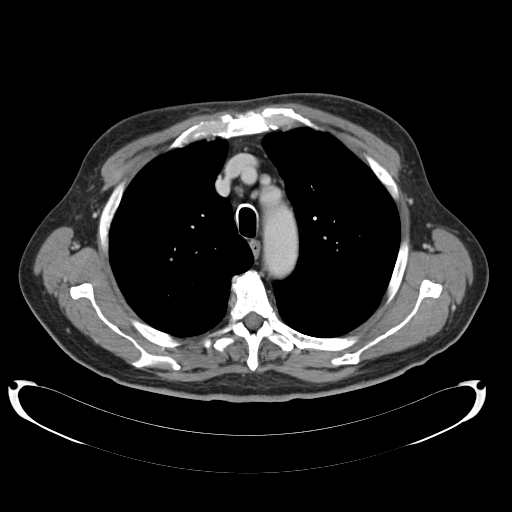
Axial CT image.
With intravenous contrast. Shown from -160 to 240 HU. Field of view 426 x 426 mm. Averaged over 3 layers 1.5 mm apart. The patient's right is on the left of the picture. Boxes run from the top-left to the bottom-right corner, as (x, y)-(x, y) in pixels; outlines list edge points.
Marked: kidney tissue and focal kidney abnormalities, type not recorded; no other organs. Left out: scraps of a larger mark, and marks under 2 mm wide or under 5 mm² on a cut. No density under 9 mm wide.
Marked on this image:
This slice is roughly 21 cm above the level of the kidneys and shows no kidney.